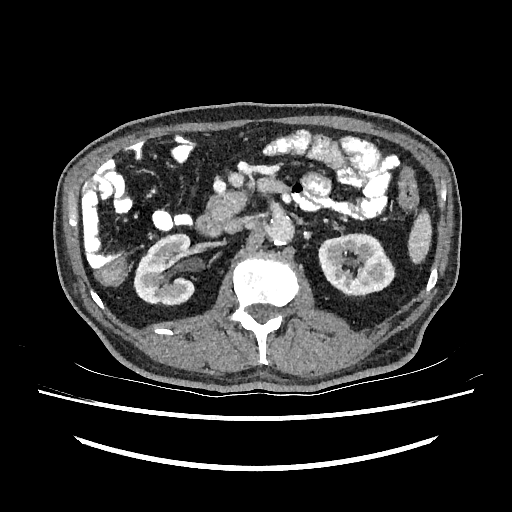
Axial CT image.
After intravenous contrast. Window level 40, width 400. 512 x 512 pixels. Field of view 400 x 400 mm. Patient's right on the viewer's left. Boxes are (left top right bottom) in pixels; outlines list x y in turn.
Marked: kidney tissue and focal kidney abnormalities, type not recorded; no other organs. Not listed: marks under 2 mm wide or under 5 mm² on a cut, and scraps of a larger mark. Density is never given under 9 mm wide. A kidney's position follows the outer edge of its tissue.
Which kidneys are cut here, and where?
Right kidney (133 232 197 307), cut through its middle third. Left kidney (317 231 397 298), cut through its upper third.
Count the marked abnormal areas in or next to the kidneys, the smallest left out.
None.
No lesion is recorded in either kidney on this cut.